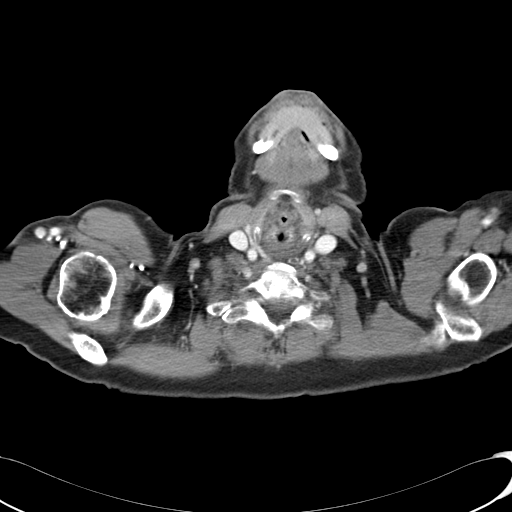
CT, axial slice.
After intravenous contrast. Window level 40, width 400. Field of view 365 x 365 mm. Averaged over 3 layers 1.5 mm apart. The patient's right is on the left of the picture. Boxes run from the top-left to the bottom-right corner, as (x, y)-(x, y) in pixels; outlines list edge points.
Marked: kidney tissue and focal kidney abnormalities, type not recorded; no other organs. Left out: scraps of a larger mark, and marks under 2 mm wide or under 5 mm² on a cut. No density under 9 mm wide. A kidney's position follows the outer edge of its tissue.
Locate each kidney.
The slice lies above the level of the kidneys, by about 25 cm; no kidney tissue is cut.
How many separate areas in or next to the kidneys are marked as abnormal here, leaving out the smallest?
None.